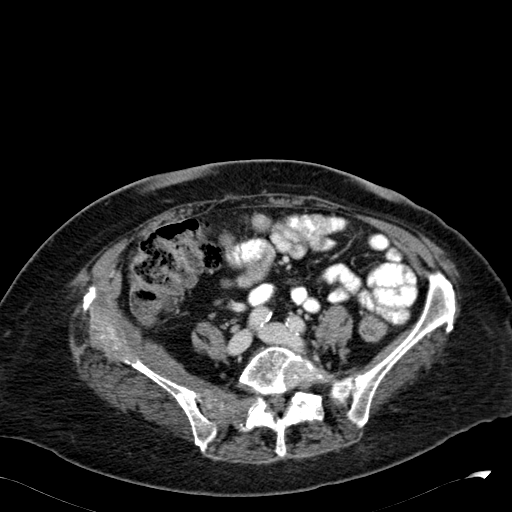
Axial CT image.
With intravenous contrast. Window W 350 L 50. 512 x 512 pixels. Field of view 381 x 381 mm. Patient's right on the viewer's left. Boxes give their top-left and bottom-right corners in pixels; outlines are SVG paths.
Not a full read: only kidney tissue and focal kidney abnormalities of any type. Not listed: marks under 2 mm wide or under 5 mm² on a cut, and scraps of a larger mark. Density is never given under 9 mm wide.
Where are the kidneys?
The slice lies below the level of the kidneys, by roughly 3 cm; no kidney tissue is cut.
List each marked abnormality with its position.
None.